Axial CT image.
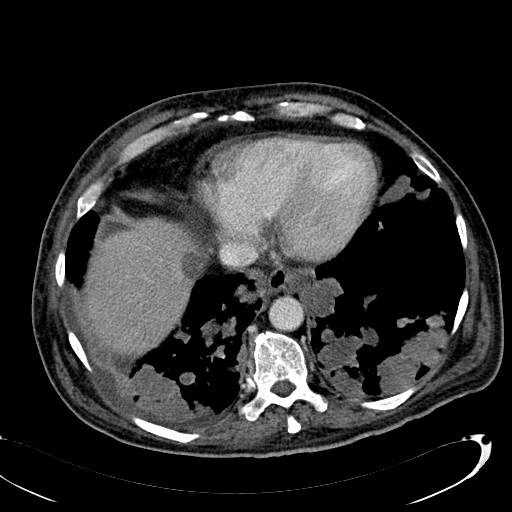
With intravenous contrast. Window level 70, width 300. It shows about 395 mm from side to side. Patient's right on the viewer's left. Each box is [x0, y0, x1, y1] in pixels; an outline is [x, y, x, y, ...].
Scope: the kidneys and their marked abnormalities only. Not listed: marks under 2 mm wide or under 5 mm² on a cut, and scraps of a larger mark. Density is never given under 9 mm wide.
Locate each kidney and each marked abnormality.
The slice lies above the level of the kidneys, by about 5 cm; no kidney tissue is cut.